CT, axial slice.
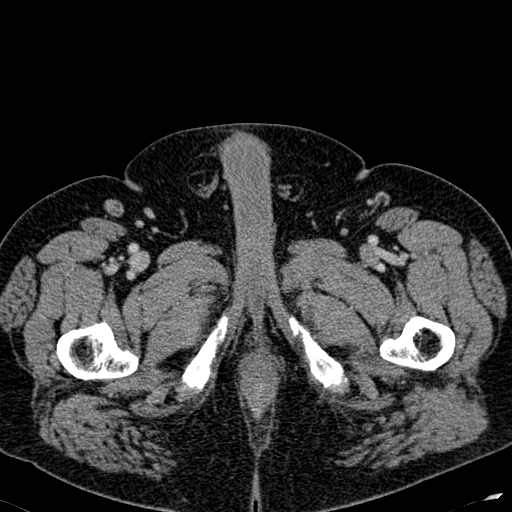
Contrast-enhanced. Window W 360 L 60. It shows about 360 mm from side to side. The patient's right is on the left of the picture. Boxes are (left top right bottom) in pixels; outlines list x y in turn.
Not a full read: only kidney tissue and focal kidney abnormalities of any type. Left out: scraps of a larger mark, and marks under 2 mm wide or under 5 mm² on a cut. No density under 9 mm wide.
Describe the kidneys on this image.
This slice is roughly 26 cm below the level of the kidneys and shows no kidney.